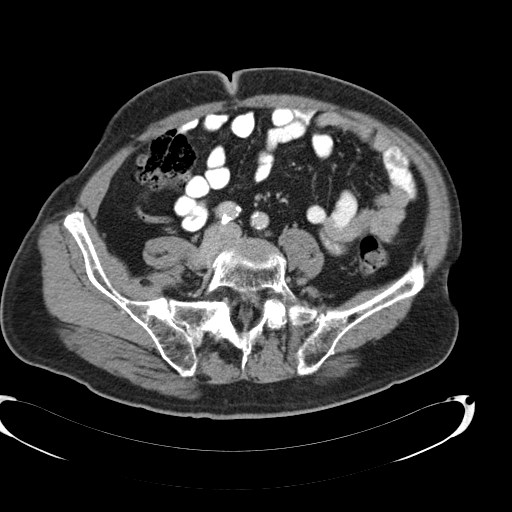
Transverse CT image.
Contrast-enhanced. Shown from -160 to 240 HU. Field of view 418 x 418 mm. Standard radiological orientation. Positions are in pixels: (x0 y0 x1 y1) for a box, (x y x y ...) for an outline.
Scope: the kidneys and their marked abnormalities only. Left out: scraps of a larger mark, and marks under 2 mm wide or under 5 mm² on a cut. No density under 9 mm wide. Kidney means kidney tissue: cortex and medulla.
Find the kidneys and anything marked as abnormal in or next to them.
The slice lies below the level of the kidneys, by roughly 5 cm; no kidney tissue is cut.